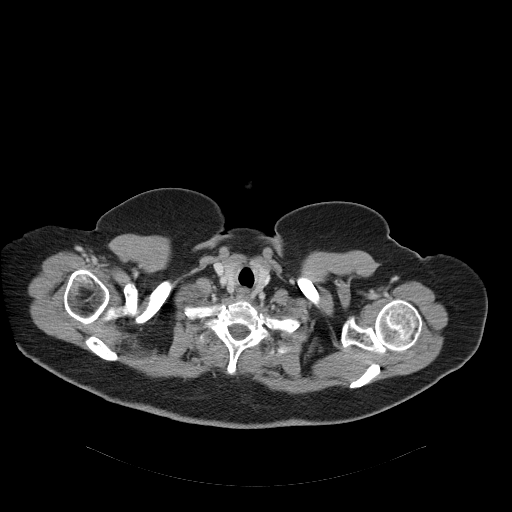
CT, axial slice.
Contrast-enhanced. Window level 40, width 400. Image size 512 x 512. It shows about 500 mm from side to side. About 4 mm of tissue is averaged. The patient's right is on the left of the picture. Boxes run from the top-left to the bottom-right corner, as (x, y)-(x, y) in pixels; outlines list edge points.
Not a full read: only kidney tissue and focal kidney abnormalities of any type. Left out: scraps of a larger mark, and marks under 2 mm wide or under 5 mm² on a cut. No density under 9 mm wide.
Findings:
No kidney is on this slice, which lies roughly 25 cm above the level of the kidneys.